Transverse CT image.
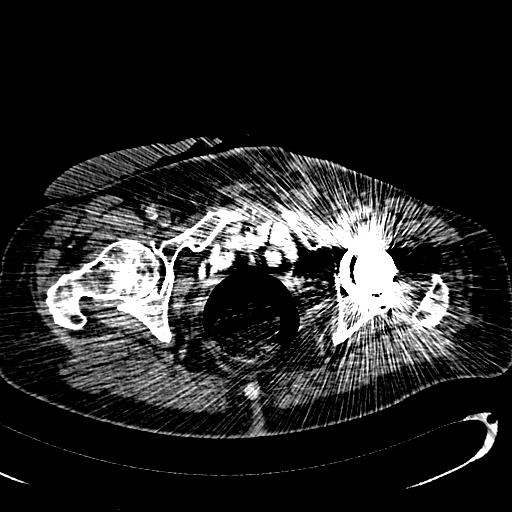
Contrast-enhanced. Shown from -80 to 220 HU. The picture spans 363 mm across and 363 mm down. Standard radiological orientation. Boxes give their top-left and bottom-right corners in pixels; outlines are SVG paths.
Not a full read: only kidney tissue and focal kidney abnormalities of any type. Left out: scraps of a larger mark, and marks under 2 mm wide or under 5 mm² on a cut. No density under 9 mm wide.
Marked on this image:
The slice lies below the level of the kidneys, by roughly 14 cm; no kidney tissue is cut.